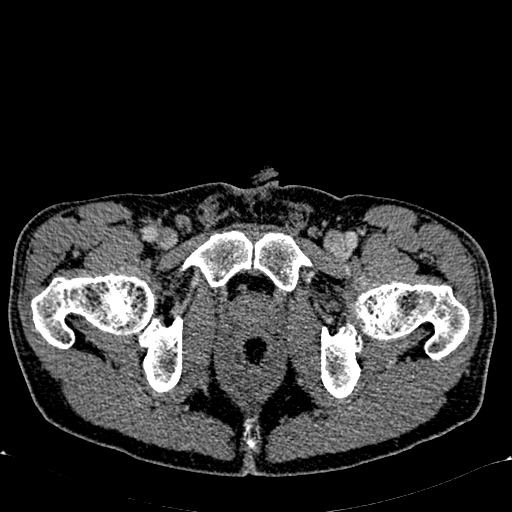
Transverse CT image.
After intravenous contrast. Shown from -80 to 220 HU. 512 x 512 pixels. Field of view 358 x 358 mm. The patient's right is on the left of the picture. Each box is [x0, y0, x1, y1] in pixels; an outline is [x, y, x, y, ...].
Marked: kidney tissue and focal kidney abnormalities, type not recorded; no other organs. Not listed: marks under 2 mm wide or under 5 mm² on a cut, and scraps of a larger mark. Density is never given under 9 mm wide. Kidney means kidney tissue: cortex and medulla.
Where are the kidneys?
No kidney is on this slice, which lies about 19 cm below the level of the kidney.
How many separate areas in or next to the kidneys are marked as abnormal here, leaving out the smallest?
None.